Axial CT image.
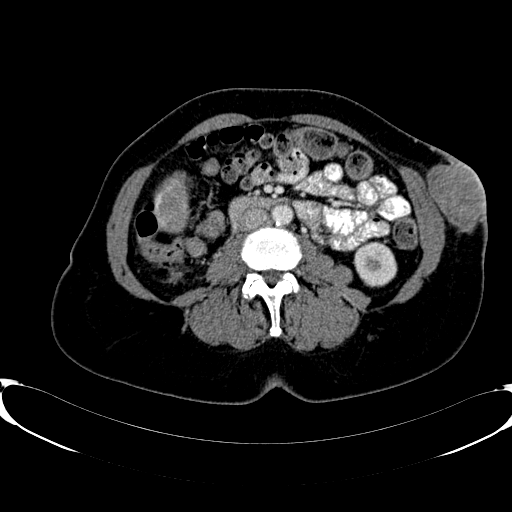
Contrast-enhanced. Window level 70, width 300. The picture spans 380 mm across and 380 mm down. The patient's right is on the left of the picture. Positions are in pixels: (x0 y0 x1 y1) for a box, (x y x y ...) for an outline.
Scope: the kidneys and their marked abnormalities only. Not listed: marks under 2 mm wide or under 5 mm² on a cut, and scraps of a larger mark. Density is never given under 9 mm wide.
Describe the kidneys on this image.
The right renal parenchyma is at (169 267 187 284). The left renal parenchyma is at (352 241 399 289), at the level of its lower pole.
No focal abnormality is marked in either kidney on this image.